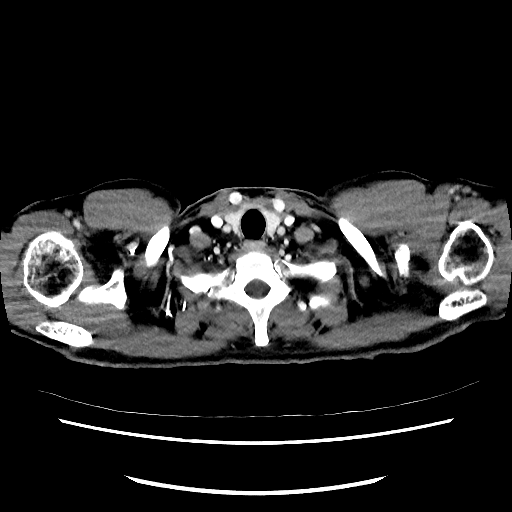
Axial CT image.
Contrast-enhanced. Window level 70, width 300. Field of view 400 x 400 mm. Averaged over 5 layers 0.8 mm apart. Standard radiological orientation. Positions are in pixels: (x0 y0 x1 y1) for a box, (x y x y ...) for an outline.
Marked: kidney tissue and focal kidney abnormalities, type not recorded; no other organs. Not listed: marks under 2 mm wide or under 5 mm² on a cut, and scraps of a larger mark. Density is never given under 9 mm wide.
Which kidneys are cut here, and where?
The slice lies above the level of the kidneys, by about 29 cm; no kidney tissue is cut.
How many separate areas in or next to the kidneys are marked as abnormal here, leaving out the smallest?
None.